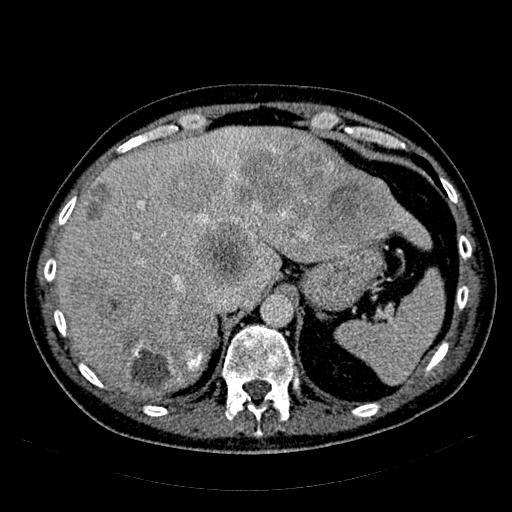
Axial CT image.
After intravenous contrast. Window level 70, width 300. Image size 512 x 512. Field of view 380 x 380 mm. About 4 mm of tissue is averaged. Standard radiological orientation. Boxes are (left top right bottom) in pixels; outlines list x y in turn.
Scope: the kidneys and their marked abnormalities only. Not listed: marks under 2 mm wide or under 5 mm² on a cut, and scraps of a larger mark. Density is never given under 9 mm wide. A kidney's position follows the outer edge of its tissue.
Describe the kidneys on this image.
This slice is less than 3 cm above the level of the kidneys and shows no kidney.